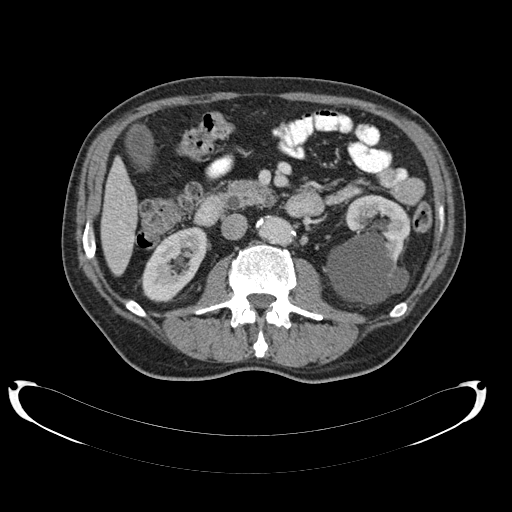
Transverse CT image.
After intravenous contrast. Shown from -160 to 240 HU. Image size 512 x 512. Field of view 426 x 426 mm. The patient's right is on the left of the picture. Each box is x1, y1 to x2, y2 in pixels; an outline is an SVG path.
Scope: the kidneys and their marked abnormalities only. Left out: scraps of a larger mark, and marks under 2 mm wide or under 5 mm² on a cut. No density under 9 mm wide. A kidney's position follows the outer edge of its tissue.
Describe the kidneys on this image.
Right kidney tissue: outline M193 227L201 229L204 232L207 239V245L204 252V259L199 265L195 275L192 280L172 299L166 302L158 300L154 301L150 299L146 295L143 287V275L146 265L158 247L169 236L184 229Z; the slice crosses its lower third. Left kidney tissue: outline M371 195L384 197L400 206L405 211L410 222V234L409 233L405 239L400 254L398 266L388 253V249L386 248L385 242L383 240V236L387 231V223L382 215H374L364 225L362 230L363 235L355 237L356 233L349 227L347 221V211L350 206L359 198Z.
Focal abnormality of the left kidney, 71 x 62 mm, outline M371 231H377L382 235L385 241V245L388 248L387 250L394 262L399 267L404 268L408 272L409 282L404 291L390 296L379 304L376 303L371 305H361L358 303L347 301L338 295L327 278L325 265L329 253L338 245L354 237L369 233Z; attenuation near 10 HU, close to water in density.
No focal abnormality is recorded in the right kidney on this cut.